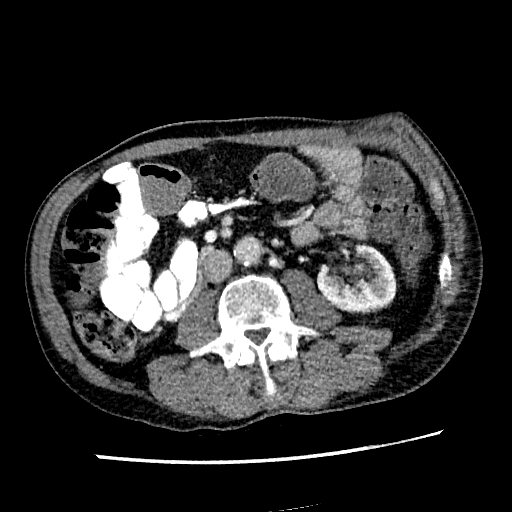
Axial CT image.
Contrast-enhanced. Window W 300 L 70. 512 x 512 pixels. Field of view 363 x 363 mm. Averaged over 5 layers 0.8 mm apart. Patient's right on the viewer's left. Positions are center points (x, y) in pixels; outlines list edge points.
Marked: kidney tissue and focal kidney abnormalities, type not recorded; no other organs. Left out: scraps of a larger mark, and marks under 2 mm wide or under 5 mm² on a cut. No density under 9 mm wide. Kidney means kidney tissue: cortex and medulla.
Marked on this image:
No right kidney on this image. Left kidney tissue: outline (356, 245) (368, 245) (369, 247) (375, 248) (376, 250) (381, 252) (384, 255) (385, 259) (391, 265) (392, 270) (394, 271) (396, 281) (395, 298) (388, 306) (376, 310) (375, 312) (348, 312) (347, 310) (340, 309) (338, 306) (334, 305) (323, 295) (317, 285) (317, 276) (319, 272) (330, 271) (331, 274) (339, 276) (339, 278) (345, 284) (352, 285) (355, 280) (355, 274) (358, 271) (355, 265) (360, 264) (361, 262) (364, 264) (361, 267) (365, 271) (367, 268) (367, 263) (362, 260) (355, 251), cut through its mid portion.
No focal abnormality is marked in the left kidney on this image.